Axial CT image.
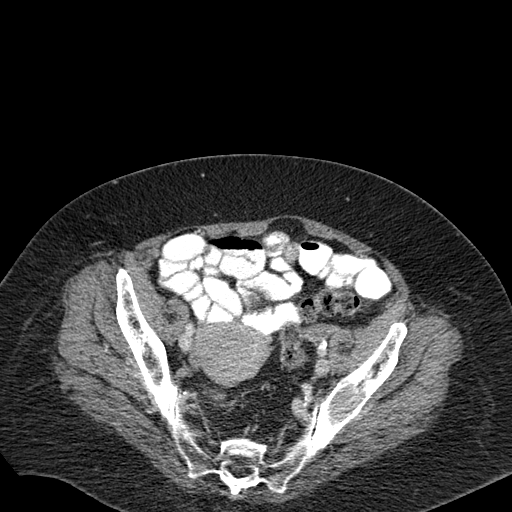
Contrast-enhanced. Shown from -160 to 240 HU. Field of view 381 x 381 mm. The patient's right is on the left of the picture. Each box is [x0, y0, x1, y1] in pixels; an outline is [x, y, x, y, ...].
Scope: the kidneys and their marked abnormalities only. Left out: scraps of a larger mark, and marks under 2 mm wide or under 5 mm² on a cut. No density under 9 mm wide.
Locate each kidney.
The slice lies below the level of the kidneys, by roughly 10 cm; no kidney tissue is cut.
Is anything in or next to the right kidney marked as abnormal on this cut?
No.
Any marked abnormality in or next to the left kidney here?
No.